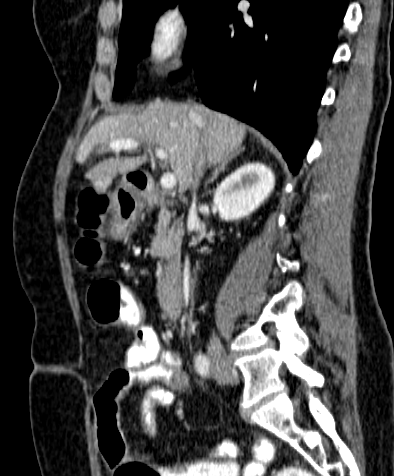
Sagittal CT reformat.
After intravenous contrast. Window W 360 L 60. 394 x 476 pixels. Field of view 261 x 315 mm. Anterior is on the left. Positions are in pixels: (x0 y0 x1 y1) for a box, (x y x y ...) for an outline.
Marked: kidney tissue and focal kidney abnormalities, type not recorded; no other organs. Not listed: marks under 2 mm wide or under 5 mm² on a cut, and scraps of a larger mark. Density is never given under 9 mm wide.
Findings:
The right renal parenchyma is at (211 161 276 222).
No focal lesion is recorded in the right kidney on this cut.